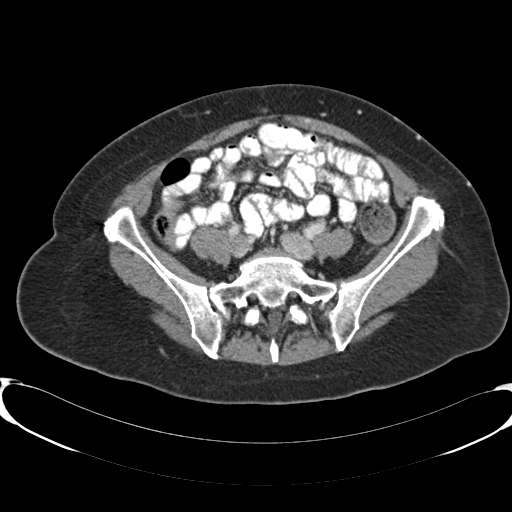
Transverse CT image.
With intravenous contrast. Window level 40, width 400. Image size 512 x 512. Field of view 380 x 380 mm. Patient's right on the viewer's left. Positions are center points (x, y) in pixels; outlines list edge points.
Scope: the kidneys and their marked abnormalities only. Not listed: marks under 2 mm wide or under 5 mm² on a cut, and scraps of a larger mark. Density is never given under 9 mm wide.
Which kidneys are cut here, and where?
The slice lies below the level of the kidneys, by roughly 6 cm; no kidney tissue is cut.
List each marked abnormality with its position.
None.